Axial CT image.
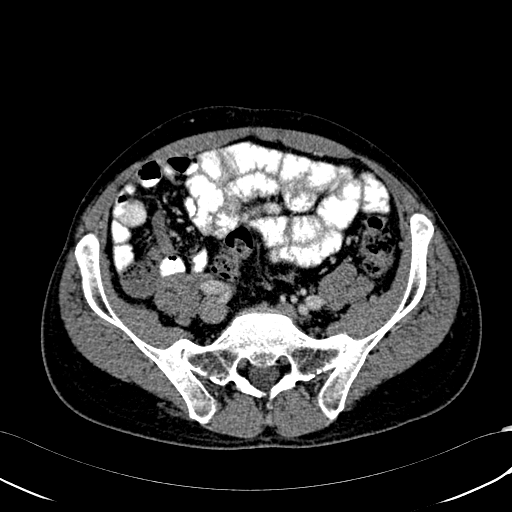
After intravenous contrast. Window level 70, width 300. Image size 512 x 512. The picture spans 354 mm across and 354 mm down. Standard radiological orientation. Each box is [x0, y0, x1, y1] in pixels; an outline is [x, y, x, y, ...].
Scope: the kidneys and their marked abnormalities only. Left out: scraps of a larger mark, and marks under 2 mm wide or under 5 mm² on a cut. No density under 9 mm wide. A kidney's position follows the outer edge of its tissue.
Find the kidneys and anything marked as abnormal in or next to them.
The slice lies below the level of the kidneys, by roughly 6 cm; no kidney tissue is cut.